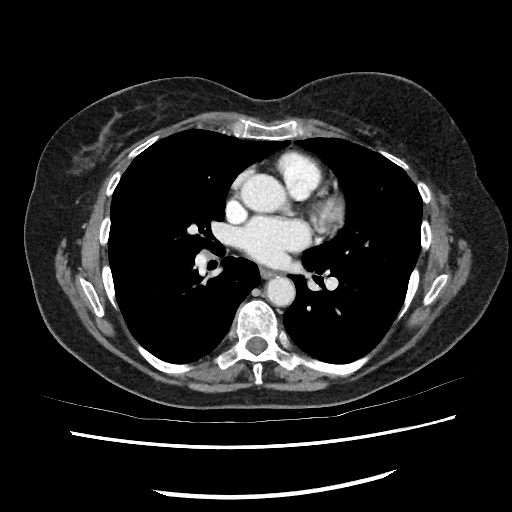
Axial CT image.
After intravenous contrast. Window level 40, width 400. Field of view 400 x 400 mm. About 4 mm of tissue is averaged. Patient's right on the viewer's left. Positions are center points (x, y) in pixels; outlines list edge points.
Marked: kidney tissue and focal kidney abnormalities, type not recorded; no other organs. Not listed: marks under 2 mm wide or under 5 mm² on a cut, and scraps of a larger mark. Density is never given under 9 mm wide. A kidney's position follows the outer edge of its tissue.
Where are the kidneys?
The slice lies above the level of the kidneys, by roughly 10 cm; no kidney tissue is cut.
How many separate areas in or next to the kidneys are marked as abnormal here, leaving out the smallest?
None.